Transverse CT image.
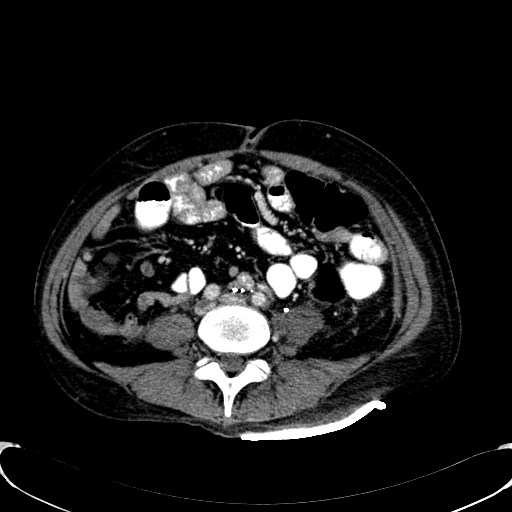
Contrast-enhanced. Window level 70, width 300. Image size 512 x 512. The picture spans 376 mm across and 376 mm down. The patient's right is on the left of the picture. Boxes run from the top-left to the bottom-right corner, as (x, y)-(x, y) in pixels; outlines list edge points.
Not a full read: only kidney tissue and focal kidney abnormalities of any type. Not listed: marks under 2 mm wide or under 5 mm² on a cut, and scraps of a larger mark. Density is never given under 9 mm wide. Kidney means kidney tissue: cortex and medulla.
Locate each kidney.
This slice is roughly 3 cm below the level of the kidneys and shows no kidney.
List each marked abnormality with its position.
None.